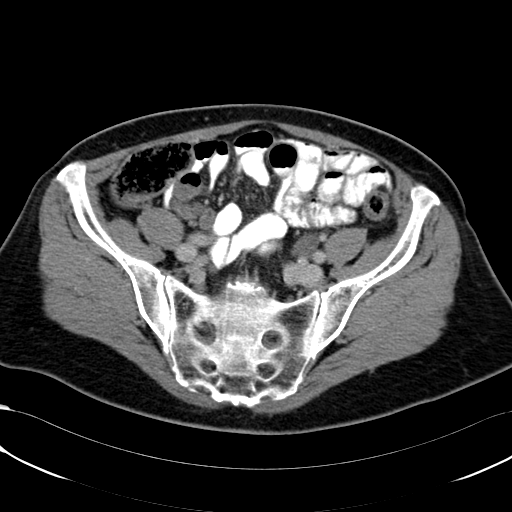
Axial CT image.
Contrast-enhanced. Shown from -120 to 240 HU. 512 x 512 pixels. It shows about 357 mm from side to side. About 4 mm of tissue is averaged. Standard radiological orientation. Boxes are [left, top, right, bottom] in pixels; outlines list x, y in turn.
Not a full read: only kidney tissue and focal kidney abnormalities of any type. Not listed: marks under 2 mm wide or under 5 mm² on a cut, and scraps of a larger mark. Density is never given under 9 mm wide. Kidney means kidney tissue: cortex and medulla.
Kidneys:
The slice lies below the level of the kidneys, by roughly 5 cm; no kidney tissue is cut.